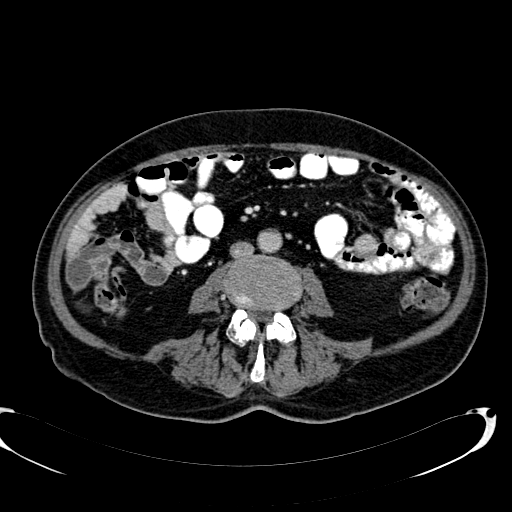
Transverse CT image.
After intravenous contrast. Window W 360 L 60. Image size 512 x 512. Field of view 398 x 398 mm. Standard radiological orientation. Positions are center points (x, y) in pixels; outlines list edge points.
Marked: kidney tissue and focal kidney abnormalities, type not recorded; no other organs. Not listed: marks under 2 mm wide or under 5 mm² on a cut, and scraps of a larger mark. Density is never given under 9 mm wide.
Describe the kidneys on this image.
The slice lies below the level of the kidneys, by less than 3 cm; no kidney tissue is cut.